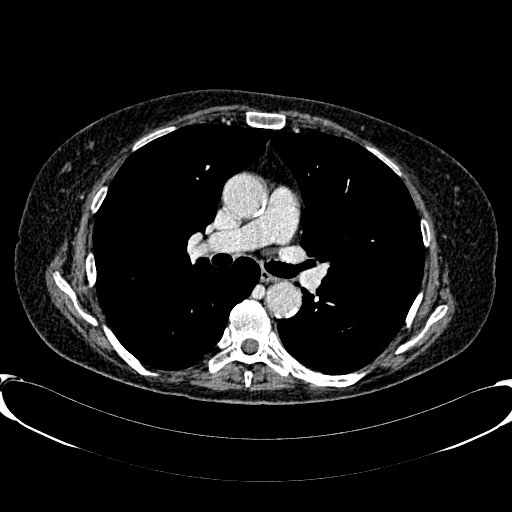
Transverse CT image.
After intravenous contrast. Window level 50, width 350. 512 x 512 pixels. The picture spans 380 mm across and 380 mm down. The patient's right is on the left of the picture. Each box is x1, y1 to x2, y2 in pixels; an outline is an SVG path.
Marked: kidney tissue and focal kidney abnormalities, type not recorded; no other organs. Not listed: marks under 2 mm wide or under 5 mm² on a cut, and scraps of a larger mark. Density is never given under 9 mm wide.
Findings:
No kidney is on this slice, which lies roughly 18 cm above the level of the kidney.